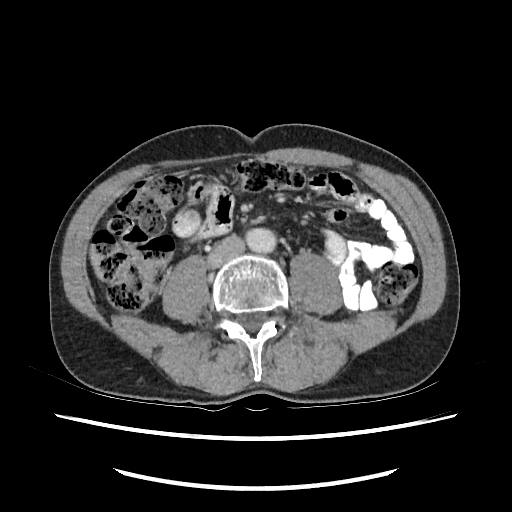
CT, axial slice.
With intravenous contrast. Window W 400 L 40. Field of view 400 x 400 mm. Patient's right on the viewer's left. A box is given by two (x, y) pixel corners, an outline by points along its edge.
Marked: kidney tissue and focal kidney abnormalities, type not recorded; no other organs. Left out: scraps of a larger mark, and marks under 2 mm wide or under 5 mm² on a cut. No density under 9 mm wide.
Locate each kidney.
The slice lies below the level of the kidneys, by less than 3 cm; no kidney tissue is cut.
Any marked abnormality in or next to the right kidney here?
No.
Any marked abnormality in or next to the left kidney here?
No.